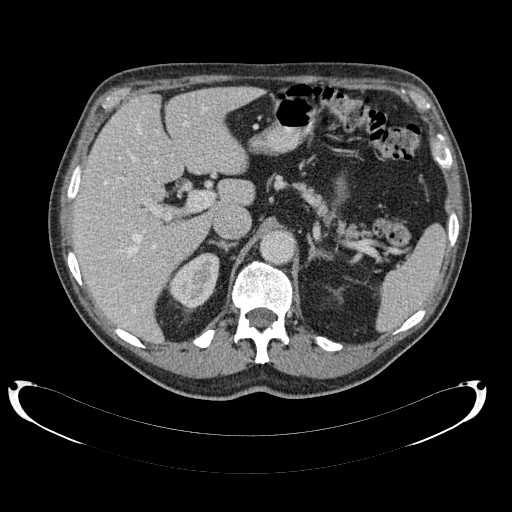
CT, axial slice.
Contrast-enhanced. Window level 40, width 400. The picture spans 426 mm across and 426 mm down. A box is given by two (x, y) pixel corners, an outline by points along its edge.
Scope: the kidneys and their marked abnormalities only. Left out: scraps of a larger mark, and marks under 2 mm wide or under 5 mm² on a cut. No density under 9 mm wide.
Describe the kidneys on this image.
Right kidney tissue: outline (203, 254) (213, 254) (219, 259) (217, 280) (213, 292) (207, 302) (201, 306) (187, 307) (178, 302) (172, 295) (172, 280) (180, 268), at the level of its upper pole. This cut lies at the very end of the left kidney.
The right kidney shows no marked focal lesion here.